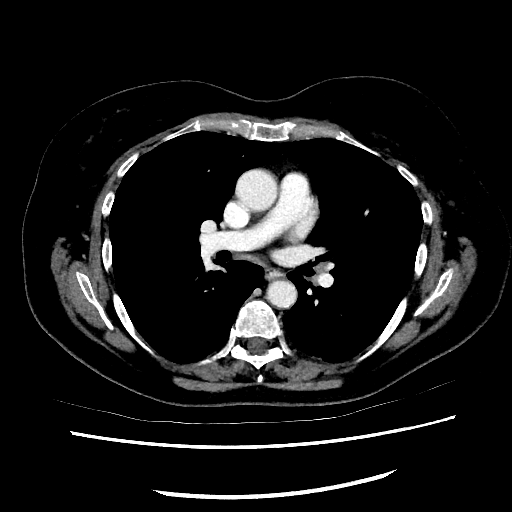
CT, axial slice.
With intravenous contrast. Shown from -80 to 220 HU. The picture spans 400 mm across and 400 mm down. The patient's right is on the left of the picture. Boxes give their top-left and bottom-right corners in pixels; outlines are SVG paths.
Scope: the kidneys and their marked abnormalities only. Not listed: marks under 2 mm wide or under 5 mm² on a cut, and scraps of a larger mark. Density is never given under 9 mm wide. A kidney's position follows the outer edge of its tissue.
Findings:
The slice lies above the level of the kidneys, by about 12 cm; no kidney tissue is cut.